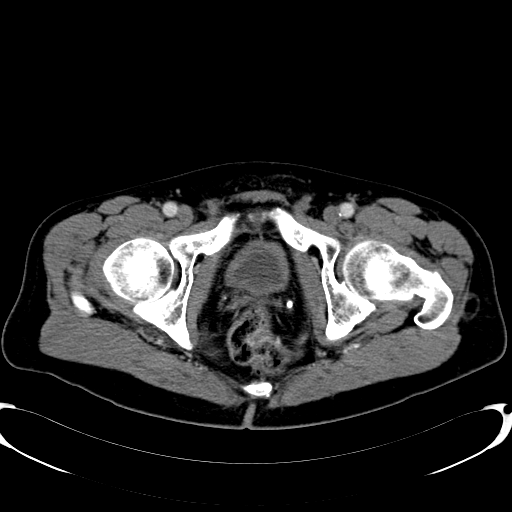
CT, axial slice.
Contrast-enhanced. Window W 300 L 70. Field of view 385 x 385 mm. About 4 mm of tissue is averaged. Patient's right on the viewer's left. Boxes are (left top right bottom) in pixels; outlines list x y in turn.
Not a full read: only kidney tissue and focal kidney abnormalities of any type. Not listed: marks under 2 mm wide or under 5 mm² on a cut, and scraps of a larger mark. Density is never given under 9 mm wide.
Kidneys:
The slice lies below the level of the kidneys, by about 17 cm; no kidney tissue is cut.